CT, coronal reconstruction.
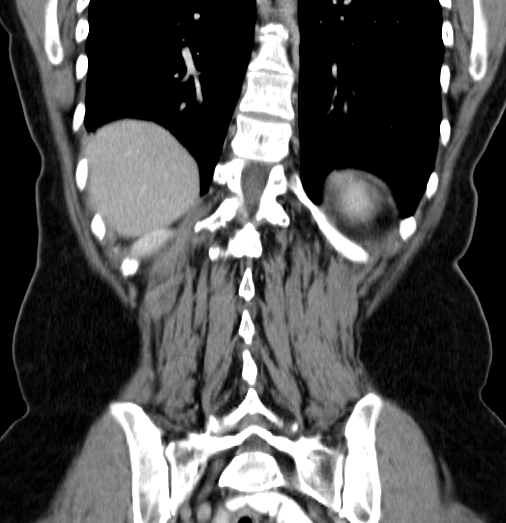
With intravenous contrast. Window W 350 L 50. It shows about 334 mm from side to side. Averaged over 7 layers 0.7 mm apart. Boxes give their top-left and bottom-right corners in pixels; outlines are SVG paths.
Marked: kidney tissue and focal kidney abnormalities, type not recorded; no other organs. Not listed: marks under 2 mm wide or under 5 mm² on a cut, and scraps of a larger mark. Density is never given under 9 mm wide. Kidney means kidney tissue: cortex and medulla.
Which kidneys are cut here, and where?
The right renal parenchyma is at x1=131 y1=225 x2=174 y2=259. The left renal parenchyma is at x1=339 y1=180 x2=375 y2=220.
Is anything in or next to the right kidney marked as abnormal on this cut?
No. The right kidney shows no marked focal lesion here.
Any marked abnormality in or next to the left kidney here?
No. No focal abnormality is marked in the left kidney on this image.